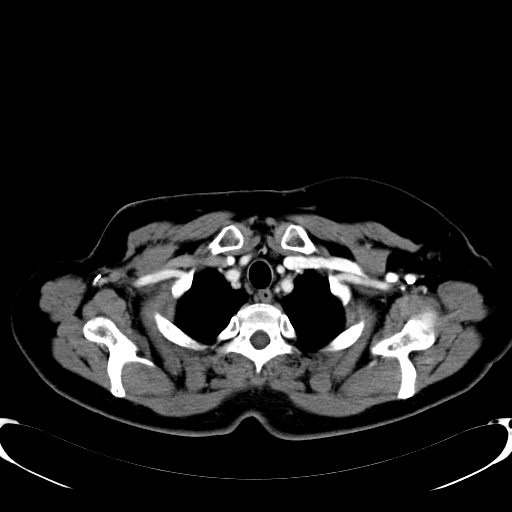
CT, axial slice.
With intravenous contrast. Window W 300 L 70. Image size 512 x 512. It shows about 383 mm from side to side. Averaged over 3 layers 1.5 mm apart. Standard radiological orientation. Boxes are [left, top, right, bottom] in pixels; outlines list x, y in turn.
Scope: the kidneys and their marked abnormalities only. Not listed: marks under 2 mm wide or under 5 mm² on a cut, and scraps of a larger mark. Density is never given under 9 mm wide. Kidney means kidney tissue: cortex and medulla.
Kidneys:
No kidney is on this slice, which lies roughly 25 cm above the level of the kidneys.